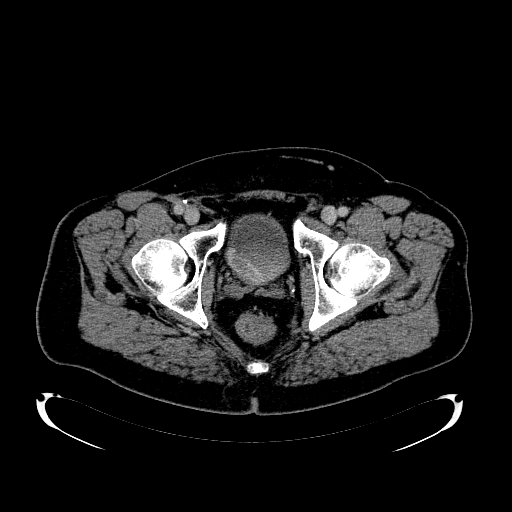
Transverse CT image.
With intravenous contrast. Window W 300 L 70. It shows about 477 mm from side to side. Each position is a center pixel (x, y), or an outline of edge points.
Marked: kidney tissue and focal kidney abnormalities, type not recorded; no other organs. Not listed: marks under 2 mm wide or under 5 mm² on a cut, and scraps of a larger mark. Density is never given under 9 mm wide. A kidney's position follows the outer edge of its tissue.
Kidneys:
No kidney is on this slice, which lies roughly 20 cm below the level of the kidneys.